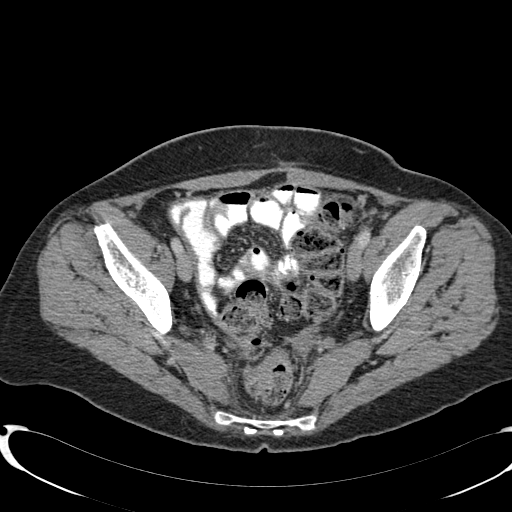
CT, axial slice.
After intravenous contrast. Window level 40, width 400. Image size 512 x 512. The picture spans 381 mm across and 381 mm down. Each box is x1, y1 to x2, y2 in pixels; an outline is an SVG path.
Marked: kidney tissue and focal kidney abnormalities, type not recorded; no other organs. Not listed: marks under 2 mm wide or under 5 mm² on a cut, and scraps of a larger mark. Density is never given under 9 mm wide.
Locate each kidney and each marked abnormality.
The slice lies below the level of the kidneys, by about 11 cm; no kidney tissue is cut.